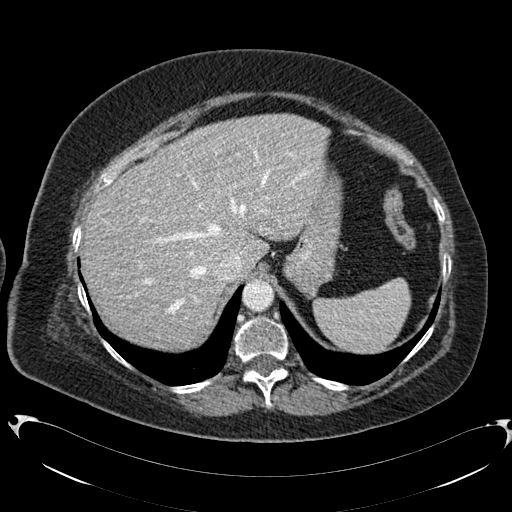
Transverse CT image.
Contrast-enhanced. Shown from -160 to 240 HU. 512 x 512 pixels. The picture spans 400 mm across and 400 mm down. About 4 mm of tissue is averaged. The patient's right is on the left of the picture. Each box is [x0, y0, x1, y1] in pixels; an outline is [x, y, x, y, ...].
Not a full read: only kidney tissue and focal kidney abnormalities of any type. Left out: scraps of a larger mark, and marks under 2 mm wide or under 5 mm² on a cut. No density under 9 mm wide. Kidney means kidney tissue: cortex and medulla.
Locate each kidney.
The slice lies above the level of the kidneys, by roughly 4 cm; no kidney tissue is cut.
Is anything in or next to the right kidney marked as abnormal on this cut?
No.
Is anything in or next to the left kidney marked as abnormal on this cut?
No.